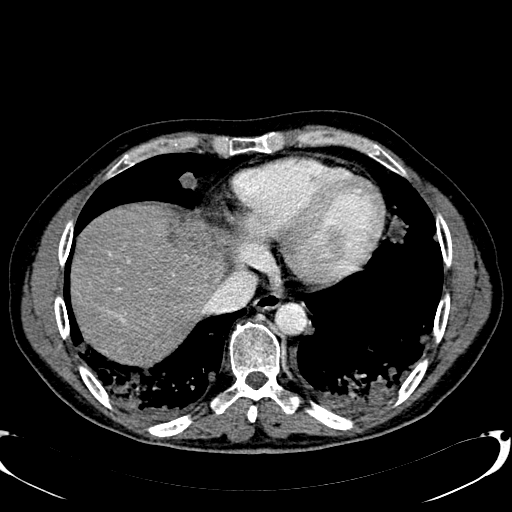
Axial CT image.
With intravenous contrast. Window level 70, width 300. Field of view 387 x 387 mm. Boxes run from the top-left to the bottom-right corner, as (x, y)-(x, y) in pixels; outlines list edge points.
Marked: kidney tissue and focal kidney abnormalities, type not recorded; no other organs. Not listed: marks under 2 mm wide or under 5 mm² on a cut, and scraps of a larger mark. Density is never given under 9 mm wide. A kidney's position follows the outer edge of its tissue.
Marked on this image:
No kidney is on this slice, which lies roughly 6 cm above the level of the kidney.